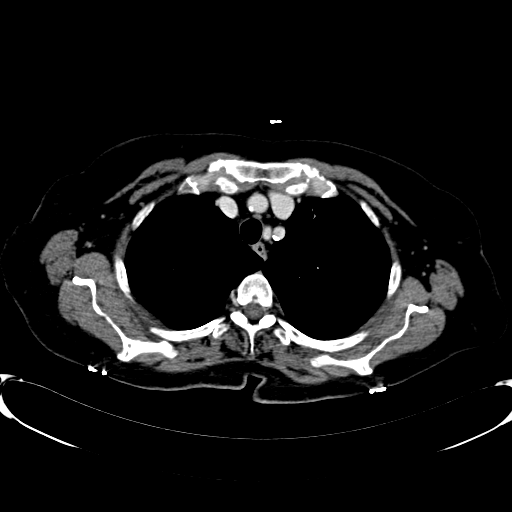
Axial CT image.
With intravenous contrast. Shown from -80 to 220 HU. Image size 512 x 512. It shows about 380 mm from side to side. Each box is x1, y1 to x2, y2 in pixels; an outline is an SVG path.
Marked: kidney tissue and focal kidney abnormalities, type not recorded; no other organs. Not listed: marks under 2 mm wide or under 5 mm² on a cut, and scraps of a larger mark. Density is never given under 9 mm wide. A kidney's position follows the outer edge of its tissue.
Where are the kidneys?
This slice is about 26 cm above the level of the kidney and shows no kidney.
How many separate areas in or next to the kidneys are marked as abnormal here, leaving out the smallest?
None.